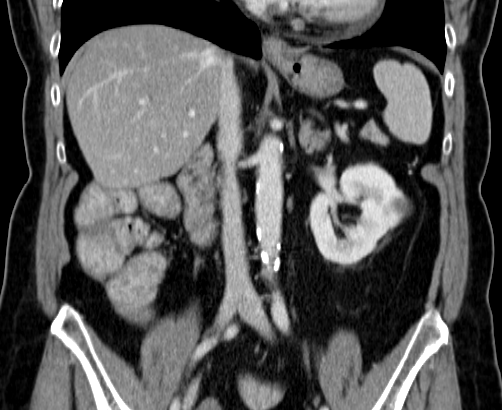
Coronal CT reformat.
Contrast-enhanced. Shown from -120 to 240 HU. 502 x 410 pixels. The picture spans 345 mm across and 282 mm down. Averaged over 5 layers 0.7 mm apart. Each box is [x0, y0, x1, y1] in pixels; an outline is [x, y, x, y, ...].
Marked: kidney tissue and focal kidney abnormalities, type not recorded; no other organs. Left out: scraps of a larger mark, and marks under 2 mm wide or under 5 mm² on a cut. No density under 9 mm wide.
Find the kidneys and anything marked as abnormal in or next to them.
The right kidney is not seen on this cut. Left kidney tissue: outline [360, 163, 378, 164, 388, 173, 392, 180, 403, 192, 402, 198, 397, 199, 394, 202, 394, 206, 400, 214, 400, 222, 377, 244, 375, 251, 352, 266, 342, 266, 321, 255, 317, 247, 312, 231, 312, 201, 318, 194, 328, 194, 332, 198, 333, 202, 330, 206, 328, 214, 330, 222, 337, 236, 341, 240, 347, 239, 348, 238, 345, 235, 345, 231, 356, 223, 360, 214, 361, 202, 357, 199, 351, 199, 344, 196, 341, 193, 340, 185, 343, 172, 349, 166].
Left renal lesion, at [393, 196, 412, 219]; seen only at its margin on this cut.